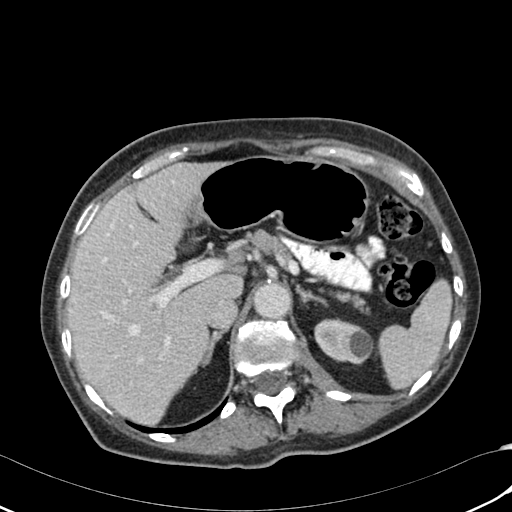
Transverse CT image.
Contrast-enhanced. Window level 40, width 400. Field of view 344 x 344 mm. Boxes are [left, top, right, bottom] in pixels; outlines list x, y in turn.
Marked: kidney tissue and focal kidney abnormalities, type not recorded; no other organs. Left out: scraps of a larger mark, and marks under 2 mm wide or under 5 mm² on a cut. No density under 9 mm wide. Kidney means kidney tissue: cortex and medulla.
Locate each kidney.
The right kidney is not seen on this cut. Left kidney tissue: outline [329, 320, 342, 321, 343, 323, 359, 327, 360, 330, 350, 338, 349, 344, 351, 351, 356, 356, 363, 359, 359, 363, 360, 364, 348, 362, 347, 360, 333, 359, 332, 357, 327, 356, 321, 350, 319, 343, 316, 339, 316, 327, 319, 325, 321, 321], at the level of its upper third.
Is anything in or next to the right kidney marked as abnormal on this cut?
No.
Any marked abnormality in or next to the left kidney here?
Yes. Abnormality of the left kidney, lateral part, 1.9 x 1.6 cm, outline [359, 330, 366, 331, 371, 336, 373, 343, 373, 347, 370, 351, 370, 353, 362, 358, 355, 356, 351, 352, 349, 345, 350, 337, 355, 332]; mean about 0 HU, close to water in density.